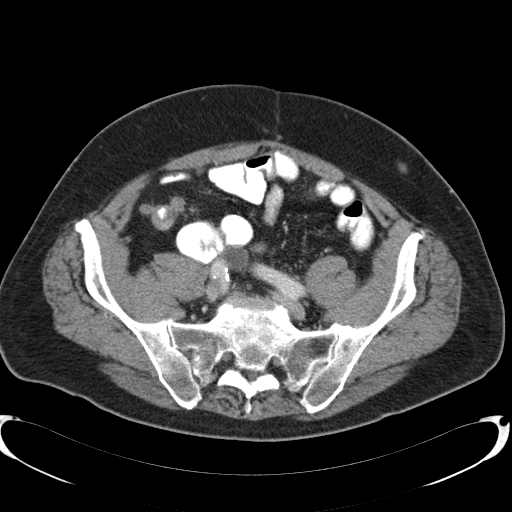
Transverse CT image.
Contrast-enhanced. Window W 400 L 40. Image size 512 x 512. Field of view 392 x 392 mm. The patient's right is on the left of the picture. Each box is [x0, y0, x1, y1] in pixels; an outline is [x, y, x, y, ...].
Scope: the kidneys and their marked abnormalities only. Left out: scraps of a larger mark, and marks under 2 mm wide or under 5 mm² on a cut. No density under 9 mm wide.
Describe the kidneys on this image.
No kidney is on this slice, which lies roughly 6 cm below the level of the kidneys.